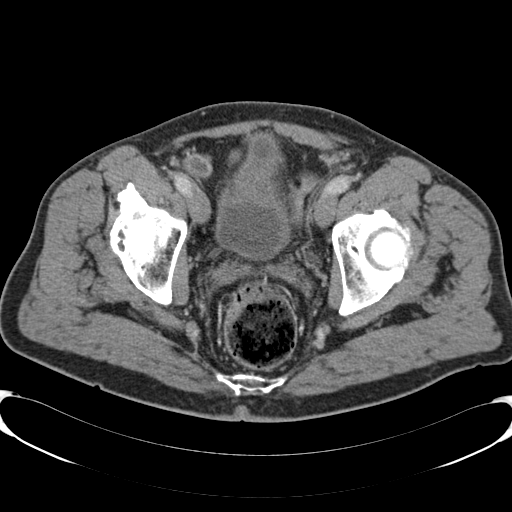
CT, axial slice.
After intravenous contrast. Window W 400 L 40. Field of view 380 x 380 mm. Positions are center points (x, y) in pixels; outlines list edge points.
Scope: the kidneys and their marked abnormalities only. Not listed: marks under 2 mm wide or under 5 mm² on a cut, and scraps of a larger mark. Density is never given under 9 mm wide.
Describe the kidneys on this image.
No kidney is on this slice, which lies roughly 14 cm below the level of the kidneys.